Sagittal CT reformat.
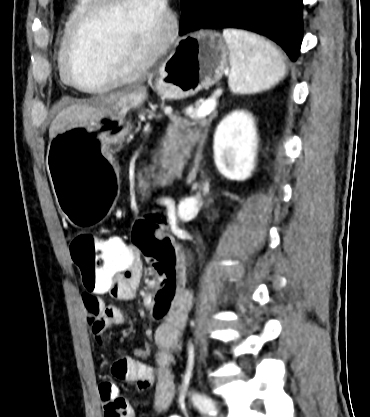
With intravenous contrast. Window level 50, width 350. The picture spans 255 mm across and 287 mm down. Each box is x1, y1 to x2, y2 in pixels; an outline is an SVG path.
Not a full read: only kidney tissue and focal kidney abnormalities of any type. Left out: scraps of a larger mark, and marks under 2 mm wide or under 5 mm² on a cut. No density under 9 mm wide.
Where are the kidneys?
Left kidney tissue: outline M236 109L247 110L254 117L258 136L257 158L255 161V166L248 178L239 182L223 177L216 168L215 160L213 157V139L216 128L224 116Z.
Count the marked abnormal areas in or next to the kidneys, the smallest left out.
None.
The left kidney shows no marked lesion here.